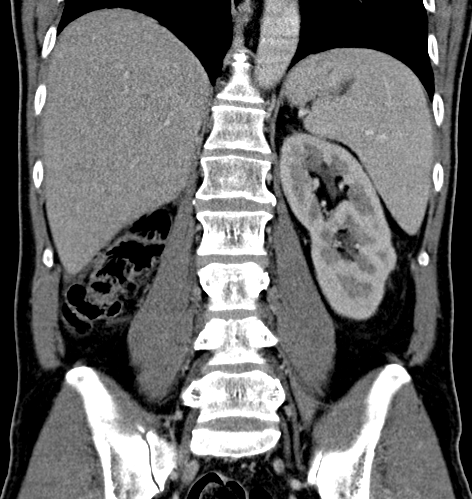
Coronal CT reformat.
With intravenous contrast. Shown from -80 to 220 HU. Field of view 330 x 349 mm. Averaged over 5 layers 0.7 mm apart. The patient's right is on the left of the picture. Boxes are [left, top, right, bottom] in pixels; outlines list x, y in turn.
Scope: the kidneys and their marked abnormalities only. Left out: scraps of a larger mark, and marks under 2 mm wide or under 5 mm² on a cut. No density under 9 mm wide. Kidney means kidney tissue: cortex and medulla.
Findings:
The right renal fossa holds no kidney. Left kidney tissue: outline [295, 132, 303, 132, 312, 136, 323, 138, 326, 141, 332, 144, 339, 145, 347, 150, 357, 160, 362, 170, 371, 180, 371, 183, 374, 186, 376, 194, 380, 200, 382, 210, 384, 212, 385, 218, 391, 231, 391, 241, 396, 253, 396, 264, 394, 270, 391, 273, 385, 288, 384, 296, 377, 311, 373, 316, 366, 320, 353, 320, 342, 316, 338, 314, 328, 302, 318, 282, 314, 263, 312, 260, 312, 246, 310, 233, 291, 211, 284, 194, 279, 165, 281, 156, 280, 149, 284, 140, 289, 135].
No focal abnormality is marked in the left kidney on this image.